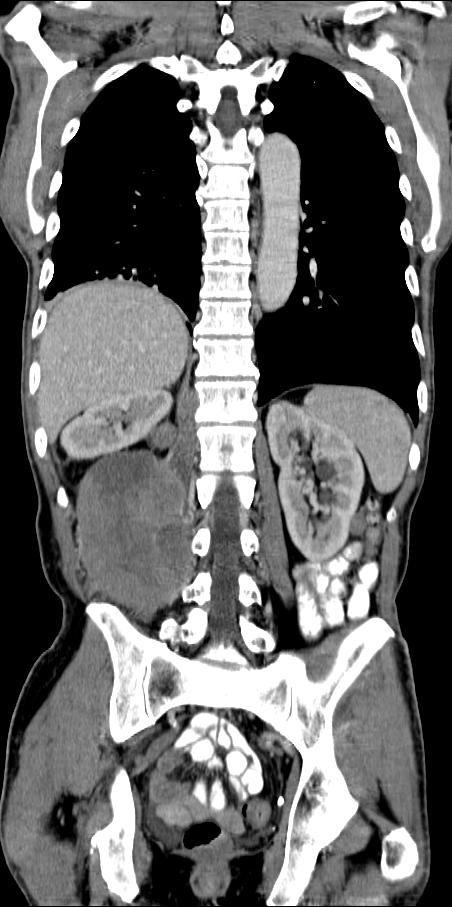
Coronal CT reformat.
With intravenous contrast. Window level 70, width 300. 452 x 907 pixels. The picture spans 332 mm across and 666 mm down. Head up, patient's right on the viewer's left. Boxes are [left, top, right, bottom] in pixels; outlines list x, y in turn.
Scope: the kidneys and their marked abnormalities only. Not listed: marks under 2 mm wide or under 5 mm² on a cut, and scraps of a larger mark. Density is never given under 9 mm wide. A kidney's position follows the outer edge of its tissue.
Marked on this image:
The right renal parenchyma is at [59, 386, 174, 461]. Left kidney tissue: [264, 398, 366, 562].
No lesion is recorded in either kidney on this cut.